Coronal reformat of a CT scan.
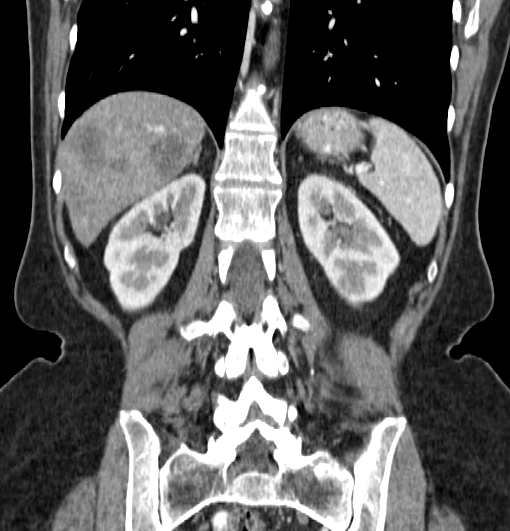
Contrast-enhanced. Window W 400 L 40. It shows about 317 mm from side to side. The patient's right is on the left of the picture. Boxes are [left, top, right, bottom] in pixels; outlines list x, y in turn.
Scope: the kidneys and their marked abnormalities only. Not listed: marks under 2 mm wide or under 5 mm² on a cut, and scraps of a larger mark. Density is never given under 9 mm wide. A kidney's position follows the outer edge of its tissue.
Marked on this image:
Right kidney tissue: outline [187, 174, 198, 174, 202, 177, 205, 182, 205, 196, 202, 202, 202, 210, 199, 216, 197, 231, 191, 243, 180, 253, 176, 266, 172, 272, 171, 278, 165, 284, 160, 292, 146, 307, 141, 307, 139, 309, 127, 309, 122, 306, 118, 296, 113, 292, 110, 285, 110, 272, 104, 263, 105, 249, 109, 237, 112, 233, 112, 230, 115, 227, 116, 223, 131, 208, 141, 203, 148, 196, 160, 191, 167, 184, 170, 184, 178, 179, 181, 179]. Left kidney tissue: outline [310, 174, 323, 174, 332, 181, 342, 184, 358, 200, 369, 208, 377, 221, 385, 230, 399, 254, 399, 263, 385, 282, 386, 284, 382, 292, 373, 299, 369, 299, 364, 302, 351, 302, 340, 294, 337, 291, 337, 289, 331, 284, 326, 275, 325, 270, 306, 245, 304, 240, 305, 239, 300, 231, 298, 189, 304, 179].
Abnormality of the left kidney, 19 by 14 mm, at [336, 274, 367, 296]; about 85 HU inside, lower than the kidney tissue beside it (about 145 HU).
The right kidney shows no marked abnormality here.